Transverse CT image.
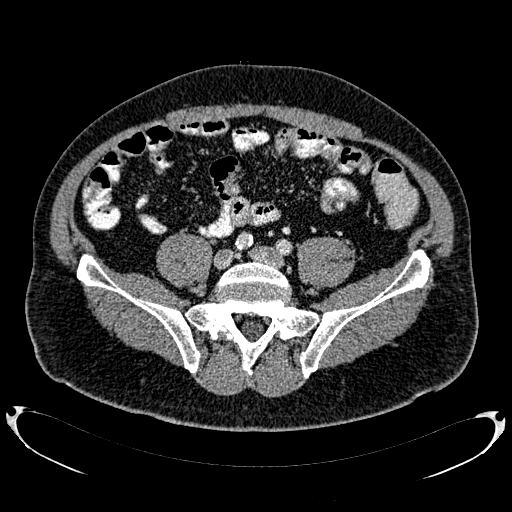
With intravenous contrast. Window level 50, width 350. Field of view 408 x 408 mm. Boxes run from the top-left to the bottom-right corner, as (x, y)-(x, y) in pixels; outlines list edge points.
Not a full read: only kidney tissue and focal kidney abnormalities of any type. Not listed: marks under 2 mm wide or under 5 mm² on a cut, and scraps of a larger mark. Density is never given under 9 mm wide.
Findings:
The slice lies below the level of the kidneys, by roughly 3 cm; no kidney tissue is cut.